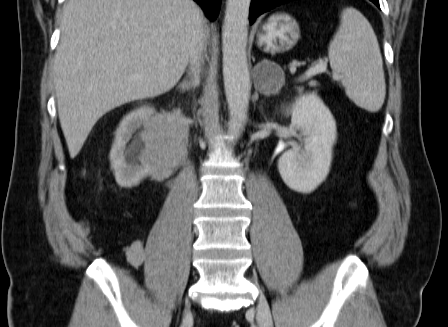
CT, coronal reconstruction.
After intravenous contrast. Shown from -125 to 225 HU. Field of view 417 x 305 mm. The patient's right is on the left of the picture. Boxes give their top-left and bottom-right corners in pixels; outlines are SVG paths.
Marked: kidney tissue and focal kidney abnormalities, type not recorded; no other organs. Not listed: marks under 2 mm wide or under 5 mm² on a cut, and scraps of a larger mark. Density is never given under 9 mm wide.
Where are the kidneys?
Right kidney tissue: outline M143 105L151 106L155 111L154 115L158 116L154 125L150 127L151 130L147 137L148 140L153 142L148 143L146 145V155L148 157L145 161L148 164L152 176L151 178L143 179L138 185L134 187H121L117 183L114 170L111 164V152L113 149L114 137L119 123L131 111Z. Left kidney tissue: outline M305 95H314L327 106L332 116L336 130L334 148L330 159L329 170L321 184L311 193H298L291 189L278 169L279 160L282 158L283 153H287L295 147H302L304 145L303 138L298 134V130L292 123L289 111L294 102L298 98Z.
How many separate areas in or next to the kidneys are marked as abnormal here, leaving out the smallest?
One.
- 68 x 41 mm focal abnormality of the right kidney, medial part, outline M174 110H181L188 118L189 124L186 136V150L183 153L184 158L172 171V174L167 178H153L151 177L152 174L148 165L145 163L147 157V153L145 150L147 149L146 144L152 142L151 140H147V136L151 129V128L149 126H151L154 123L158 116H162L164 111Z; about 65 HU inside, close to the kidney tissue beside it (about 55 HU).
No focal abnormality is marked in the left kidney on this image.